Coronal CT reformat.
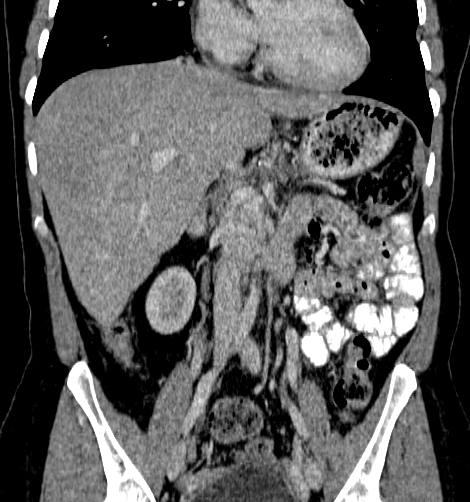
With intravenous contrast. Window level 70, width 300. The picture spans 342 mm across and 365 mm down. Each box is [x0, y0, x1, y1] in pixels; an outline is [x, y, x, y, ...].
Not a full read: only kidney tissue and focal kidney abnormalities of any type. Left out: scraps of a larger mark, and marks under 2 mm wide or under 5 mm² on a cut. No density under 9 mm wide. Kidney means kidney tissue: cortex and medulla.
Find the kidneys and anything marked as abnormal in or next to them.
The right renal parenchyma is at [142, 264, 199, 336]. The left kidney is not seen on this cut.
The right kidney shows no marked focal lesion here.